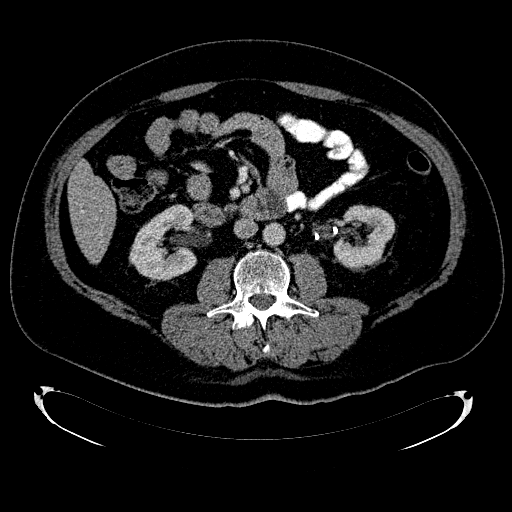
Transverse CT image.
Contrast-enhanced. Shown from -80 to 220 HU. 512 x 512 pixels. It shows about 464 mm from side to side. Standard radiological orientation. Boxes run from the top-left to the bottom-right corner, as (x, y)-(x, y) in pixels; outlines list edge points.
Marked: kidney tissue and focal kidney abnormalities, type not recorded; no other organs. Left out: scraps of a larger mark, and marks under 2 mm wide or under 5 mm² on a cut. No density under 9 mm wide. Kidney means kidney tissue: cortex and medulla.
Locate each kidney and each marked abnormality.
Right kidney tissue: (128, 203)-(199, 283), at the level of its interpolar region. Left kidney tissue: (331, 204)-(397, 270).
No focal abnormality is marked in either kidney on this image.